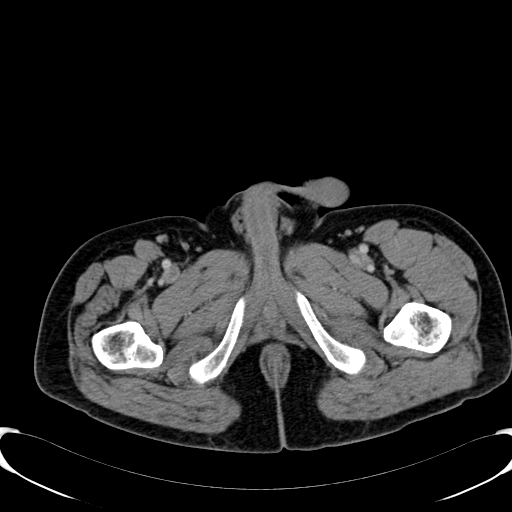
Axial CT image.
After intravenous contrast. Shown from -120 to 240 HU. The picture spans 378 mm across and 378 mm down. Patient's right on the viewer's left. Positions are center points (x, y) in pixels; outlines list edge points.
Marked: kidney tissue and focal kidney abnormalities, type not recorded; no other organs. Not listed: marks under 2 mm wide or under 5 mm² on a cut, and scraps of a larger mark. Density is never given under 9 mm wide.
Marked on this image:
This slice is about 20 cm below the level of the kidney and shows no kidney.